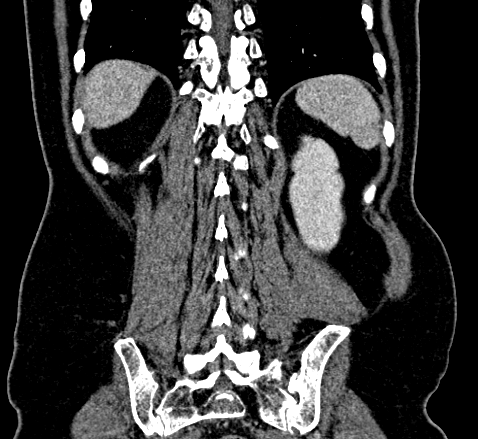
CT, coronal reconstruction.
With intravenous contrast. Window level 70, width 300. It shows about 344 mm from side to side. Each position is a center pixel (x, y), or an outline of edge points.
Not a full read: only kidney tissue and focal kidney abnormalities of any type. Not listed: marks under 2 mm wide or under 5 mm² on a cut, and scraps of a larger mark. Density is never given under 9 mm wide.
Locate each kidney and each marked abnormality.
No right kidney on this image. Left kidney tissue: outline (304, 134) (310, 134) (314, 137) (321, 138) (327, 142) (334, 150) (339, 160) (338, 170) (341, 174) (341, 179) (344, 182) (344, 190) (342, 192) (342, 211) (345, 213) (345, 219) (343, 222) (343, 231) (338, 239) (338, 243) (331, 249) (330, 252) (326, 254) (313, 252) (305, 244) (305, 240) (293, 216) (291, 202) (289, 200) (289, 186) (291, 184) (292, 176) (292, 161) (294, 159) (294, 156) (298, 152) (298, 148) (302, 146) (302, 141) (300, 137).
No focal abnormality is marked in the left kidney on this image.